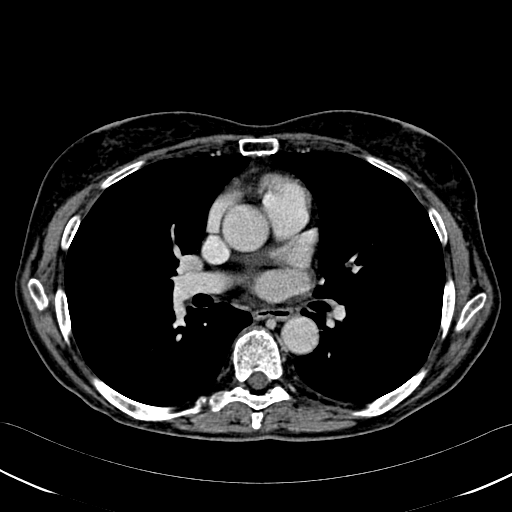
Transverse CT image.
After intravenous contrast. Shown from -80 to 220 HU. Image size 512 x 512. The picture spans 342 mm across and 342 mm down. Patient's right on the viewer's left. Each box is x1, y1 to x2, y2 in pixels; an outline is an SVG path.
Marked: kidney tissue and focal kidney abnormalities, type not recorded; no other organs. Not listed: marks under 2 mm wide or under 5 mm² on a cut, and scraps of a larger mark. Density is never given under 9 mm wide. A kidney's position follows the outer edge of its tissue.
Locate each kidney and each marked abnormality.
This slice is about 14 cm above the level of the kidneys and shows no kidney.